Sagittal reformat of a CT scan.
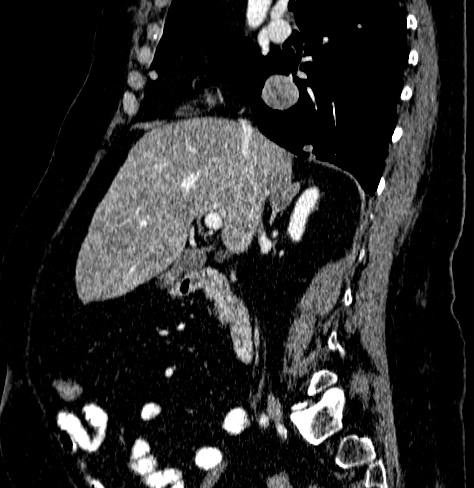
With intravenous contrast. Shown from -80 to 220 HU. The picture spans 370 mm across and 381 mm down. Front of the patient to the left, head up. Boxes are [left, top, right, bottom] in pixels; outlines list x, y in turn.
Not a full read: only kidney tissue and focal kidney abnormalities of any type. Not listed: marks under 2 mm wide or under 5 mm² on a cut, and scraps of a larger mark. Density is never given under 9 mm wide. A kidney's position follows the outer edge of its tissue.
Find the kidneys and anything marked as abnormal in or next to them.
The right renal parenchyma is at [287, 186, 321, 243].
The right kidney shows no marked focal lesion here.